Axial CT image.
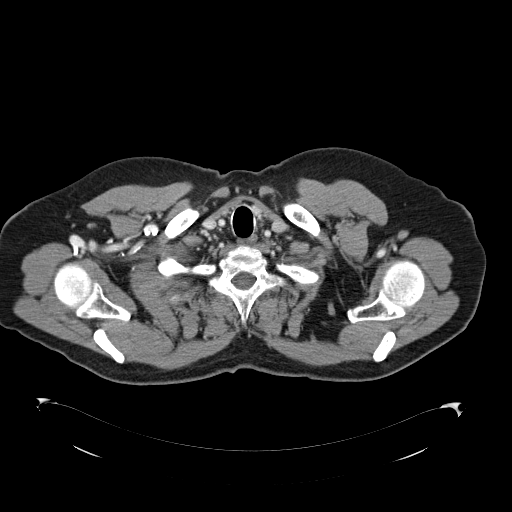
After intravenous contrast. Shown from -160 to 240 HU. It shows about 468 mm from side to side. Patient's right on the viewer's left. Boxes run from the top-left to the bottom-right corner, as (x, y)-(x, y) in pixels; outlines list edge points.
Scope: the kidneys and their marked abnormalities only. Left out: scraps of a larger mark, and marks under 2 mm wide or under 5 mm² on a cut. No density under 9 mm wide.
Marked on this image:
This slice is about 26 cm above the level of the kidneys and shows no kidney.